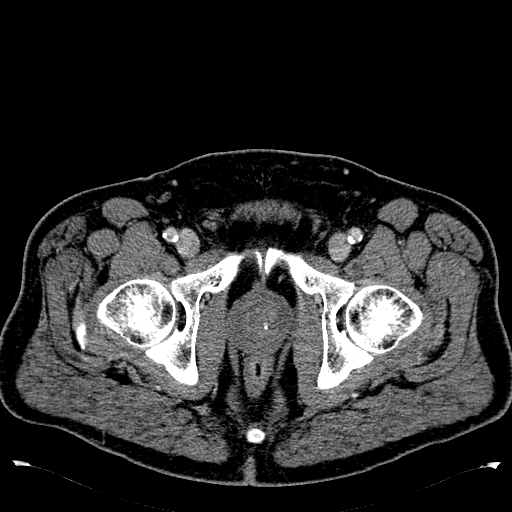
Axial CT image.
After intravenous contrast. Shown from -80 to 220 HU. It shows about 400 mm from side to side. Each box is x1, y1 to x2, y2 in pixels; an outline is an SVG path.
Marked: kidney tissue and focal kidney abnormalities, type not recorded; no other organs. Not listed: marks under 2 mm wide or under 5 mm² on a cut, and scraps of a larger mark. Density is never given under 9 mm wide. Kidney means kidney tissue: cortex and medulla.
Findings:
The slice lies below the level of the kidneys, by about 19 cm; no kidney tissue is cut.